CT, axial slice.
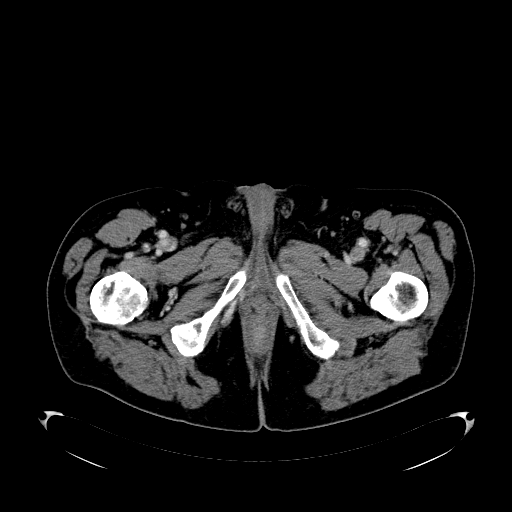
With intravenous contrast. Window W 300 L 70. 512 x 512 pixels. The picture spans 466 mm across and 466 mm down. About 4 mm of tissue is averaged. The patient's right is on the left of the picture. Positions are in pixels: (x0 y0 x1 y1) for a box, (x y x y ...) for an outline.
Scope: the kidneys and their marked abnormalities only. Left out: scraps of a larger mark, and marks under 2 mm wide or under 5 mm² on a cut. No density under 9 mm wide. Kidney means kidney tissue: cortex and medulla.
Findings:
This slice is roughly 26 cm below the level of the kidneys and shows no kidney.